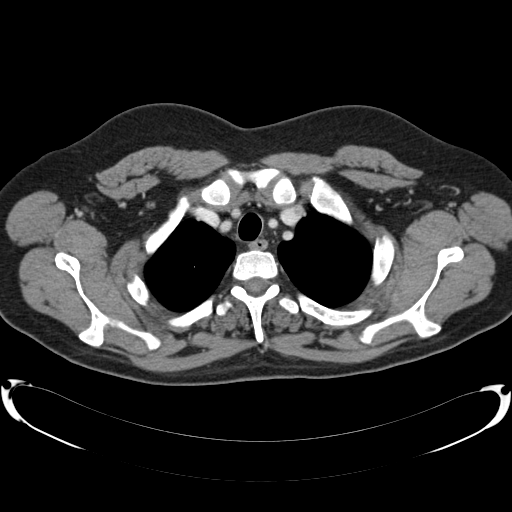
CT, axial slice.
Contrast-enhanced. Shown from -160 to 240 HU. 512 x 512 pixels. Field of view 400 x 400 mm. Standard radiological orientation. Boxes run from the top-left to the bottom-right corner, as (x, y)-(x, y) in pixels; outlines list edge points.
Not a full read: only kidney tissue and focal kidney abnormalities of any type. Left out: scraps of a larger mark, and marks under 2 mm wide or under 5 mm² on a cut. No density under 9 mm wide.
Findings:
No kidney is on this slice, which lies roughly 25 cm above the level of the kidneys.